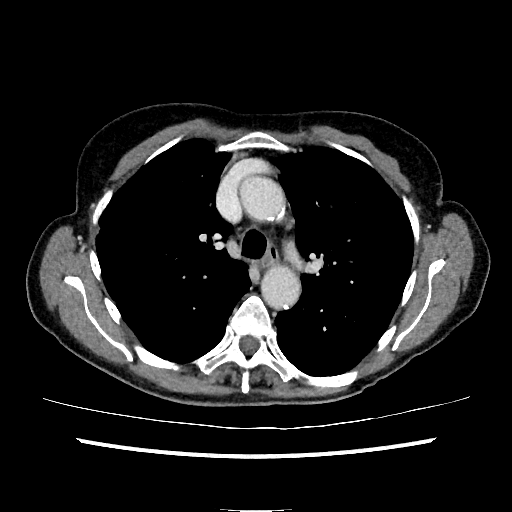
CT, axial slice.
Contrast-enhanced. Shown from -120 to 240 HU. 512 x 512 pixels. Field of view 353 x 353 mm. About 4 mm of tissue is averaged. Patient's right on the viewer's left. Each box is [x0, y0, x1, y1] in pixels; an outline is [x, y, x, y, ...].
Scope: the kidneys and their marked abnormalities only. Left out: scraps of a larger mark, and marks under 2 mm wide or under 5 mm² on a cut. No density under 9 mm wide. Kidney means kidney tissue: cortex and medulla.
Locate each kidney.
This slice is about 17 cm above the level of the kidneys and shows no kidney.
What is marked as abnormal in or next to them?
None.